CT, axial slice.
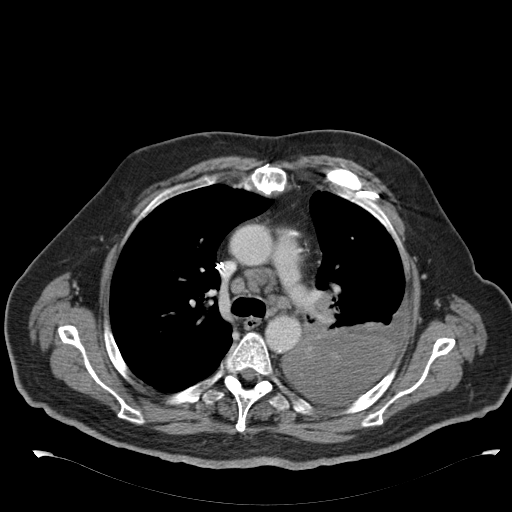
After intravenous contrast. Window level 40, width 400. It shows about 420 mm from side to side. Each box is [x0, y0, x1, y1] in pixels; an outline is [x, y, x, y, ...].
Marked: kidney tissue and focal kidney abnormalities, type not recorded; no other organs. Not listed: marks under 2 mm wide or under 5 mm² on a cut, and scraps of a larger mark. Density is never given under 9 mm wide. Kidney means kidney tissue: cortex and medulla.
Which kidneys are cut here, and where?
No kidney is on this slice, which lies roughly 19 cm above the level of the kidneys.
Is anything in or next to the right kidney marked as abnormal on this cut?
No.
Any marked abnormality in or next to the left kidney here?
No.